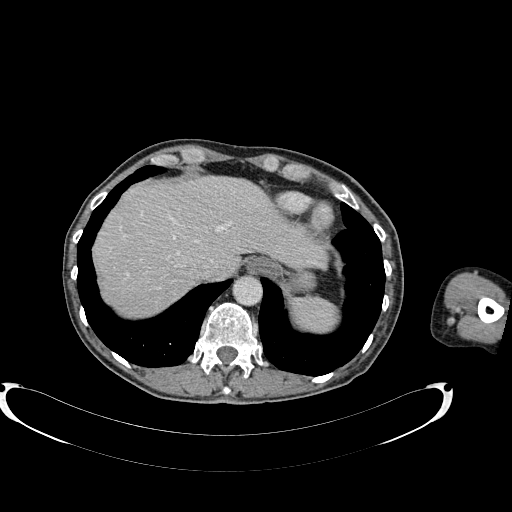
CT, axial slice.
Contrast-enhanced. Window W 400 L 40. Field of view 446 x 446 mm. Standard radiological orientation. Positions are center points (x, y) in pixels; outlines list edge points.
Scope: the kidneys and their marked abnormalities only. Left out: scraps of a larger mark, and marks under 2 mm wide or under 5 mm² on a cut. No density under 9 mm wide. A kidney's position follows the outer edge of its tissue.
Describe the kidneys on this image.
The slice lies above the level of the kidneys, by about 3 cm; no kidney tissue is cut.